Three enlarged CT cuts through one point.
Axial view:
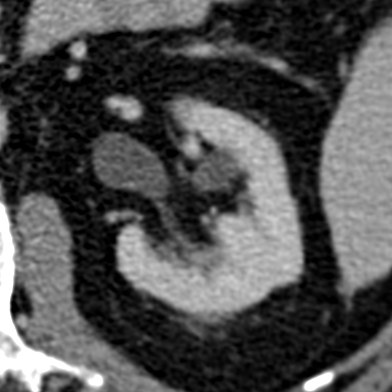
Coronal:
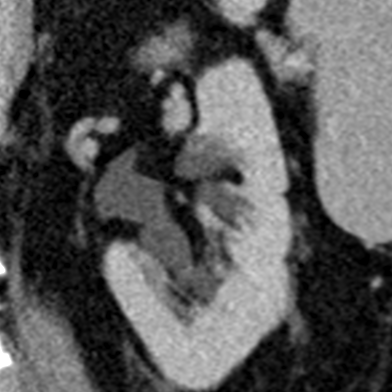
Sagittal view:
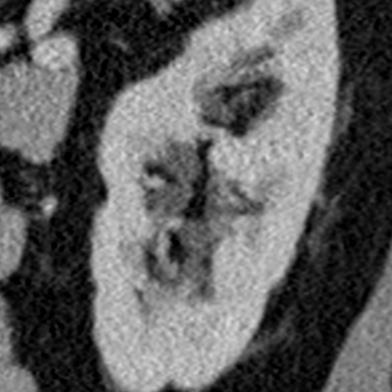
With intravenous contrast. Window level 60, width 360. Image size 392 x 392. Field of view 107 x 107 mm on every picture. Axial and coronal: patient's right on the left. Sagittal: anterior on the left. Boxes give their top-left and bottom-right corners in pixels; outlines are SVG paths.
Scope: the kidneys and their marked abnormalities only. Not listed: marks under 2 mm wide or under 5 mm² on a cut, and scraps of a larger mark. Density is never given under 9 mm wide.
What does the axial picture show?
Left kidney tissue: outline M186 101L244 116L248 121L265 127L266 131L281 144L284 153L287 179L292 185V192L295 197L298 230L303 246V267L295 280L279 286L275 291L269 293L264 300L240 312L223 315H196L178 310L157 296L138 290L133 283L127 280L119 267L118 238L126 227H136L142 230L159 250L182 255L193 250H212L215 242V224L219 217L237 215L252 209V195L247 191L244 176L237 172L226 156L217 151L211 143L207 142L202 135L195 132L179 117L177 107Z, at the level of its middle third.
Marked area at the sinus of the left kidney, at x1=199 y1=150 x2=235 y2=187; as with every area marked in the sinus, lesion and collecting system are not told apart; attenuation near 5 HU, near water density.
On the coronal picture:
Left kidney tissue: outline M229 61L243 62L255 74L273 112L277 135L282 142L287 166L286 199L293 223L292 246L287 262L289 290L283 310L275 326L233 373L209 391H186L170 385L159 373L144 344L127 322L124 312L108 283L105 273V258L108 250L117 242L140 249L148 258L150 280L153 287L164 295L170 308L184 322L191 321L201 311L212 305L217 288L226 272V232L234 223V212L237 204L234 193L242 176L230 157L198 145L199 111L196 102V87L199 77L208 69Z.
Area marked in the left renal sinus, at x1=140 y1=232 x2=182 y2=254; seen only at its margin on this cut. Area marked in the left renal sinus, at x1=177 y1=148 x2=221 y2=171. Marked area at the sinus of the left kidney, at x1=197 y1=190 x2=237 y2=210.
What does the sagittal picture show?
Left kidney tissue: x1=87 y1=0 x2=345 y2=391.
Area marked in the left renal sinus, at x1=149 y1=190 x2=188 y2=209. Area marked in the left renal sinus, at x1=163 y1=146 x2=194 y2=171. Marked area at the sinus of the left kidney, at x1=181 y1=220 x2=215 y2=261.
The marked area at x1=199 y1=150 x2=235 y2=187 (axial), x1=197 y1=190 x2=237 y2=210 (coronal) and x1=149 y1=190 x2=188 y2=209 (sagittal) is one and the same: left renal sinus.